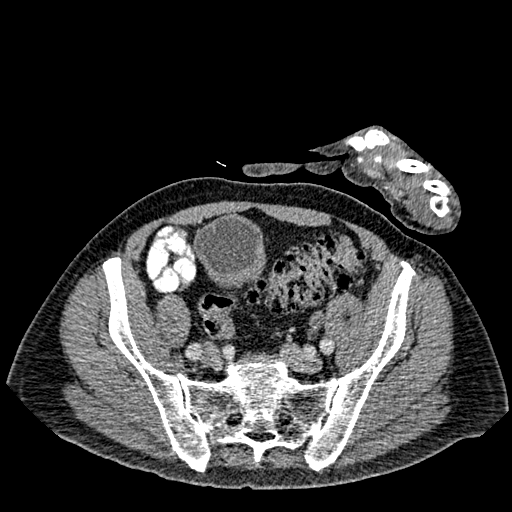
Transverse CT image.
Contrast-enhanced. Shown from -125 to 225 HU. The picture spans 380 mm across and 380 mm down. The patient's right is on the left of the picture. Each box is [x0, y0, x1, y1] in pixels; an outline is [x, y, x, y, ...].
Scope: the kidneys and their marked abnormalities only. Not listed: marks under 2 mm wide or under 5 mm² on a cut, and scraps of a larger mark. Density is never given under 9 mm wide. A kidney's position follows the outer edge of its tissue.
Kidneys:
This slice is about 8 cm below the level of the kidney and shows no kidney.